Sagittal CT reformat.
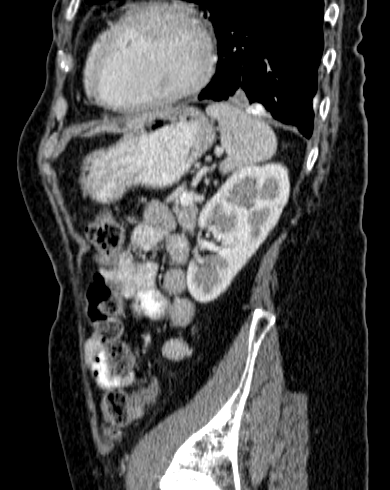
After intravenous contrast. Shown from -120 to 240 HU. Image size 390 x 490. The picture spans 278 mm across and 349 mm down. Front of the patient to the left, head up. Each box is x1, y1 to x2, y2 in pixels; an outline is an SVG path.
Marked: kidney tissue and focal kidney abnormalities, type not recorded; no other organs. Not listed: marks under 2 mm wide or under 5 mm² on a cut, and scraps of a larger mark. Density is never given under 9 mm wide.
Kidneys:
Left kidney tissue: x1=185 y1=162 x2=291 y2=305.
No focal abnormality is marked in the left kidney on this image.